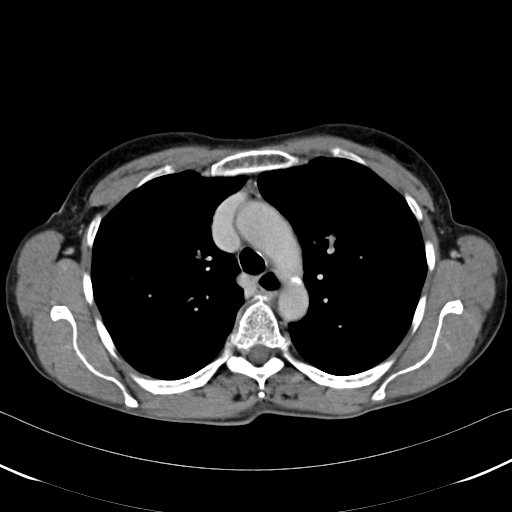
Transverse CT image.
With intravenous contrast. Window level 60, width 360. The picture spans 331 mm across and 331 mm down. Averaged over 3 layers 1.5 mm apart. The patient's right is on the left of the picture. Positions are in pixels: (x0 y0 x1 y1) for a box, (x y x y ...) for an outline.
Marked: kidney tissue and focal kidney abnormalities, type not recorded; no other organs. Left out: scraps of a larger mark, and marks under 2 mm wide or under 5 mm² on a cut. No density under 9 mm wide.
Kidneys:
The slice lies above the level of the kidneys, by roughly 18 cm; no kidney tissue is cut.